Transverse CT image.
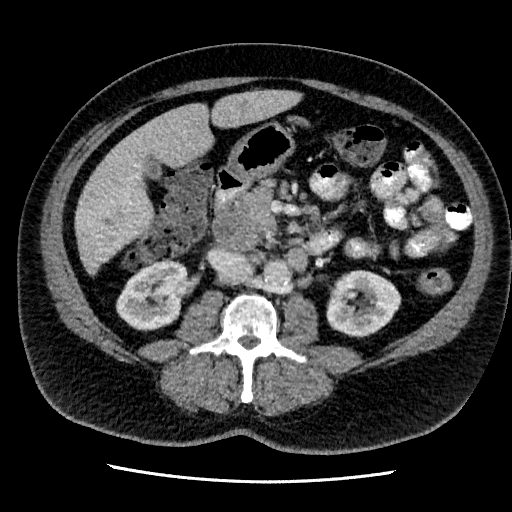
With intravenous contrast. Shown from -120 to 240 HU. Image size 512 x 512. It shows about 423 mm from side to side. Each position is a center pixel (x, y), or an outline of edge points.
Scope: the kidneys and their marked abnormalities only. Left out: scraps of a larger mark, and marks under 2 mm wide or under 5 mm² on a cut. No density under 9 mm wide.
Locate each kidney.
Right kidney tissue: outline (165, 261) (180, 263) (186, 268) (187, 271) (187, 282) (185, 286) (187, 290) (186, 294) (179, 296) (179, 316) (171, 323) (163, 325) (156, 329) (137, 329) (128, 324) (125, 320) (120, 318) (117, 311) (117, 301) (125, 288) (127, 282) (133, 276) (147, 267), at the level of its mid portion. Left kidney tissue: outline (353, 271) (368, 271) (384, 277) (386, 280) (391, 282) (396, 287) (398, 292) (401, 294) (402, 298) (401, 306) (399, 307) (399, 310) (395, 314) (391, 322) (388, 323) (379, 332) (368, 336) (352, 336) (339, 332) (338, 330) (330, 326) (327, 317) (328, 305) (332, 300) (336, 284) (341, 278); the slice crosses its mid portion.
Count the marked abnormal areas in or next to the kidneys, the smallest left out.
None to list on this cut.
No focal lesion is recorded in the right kidney on this cut.